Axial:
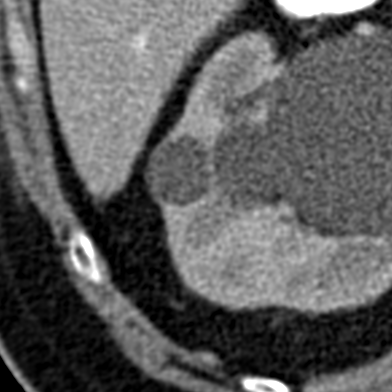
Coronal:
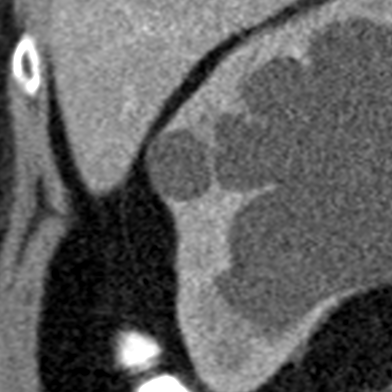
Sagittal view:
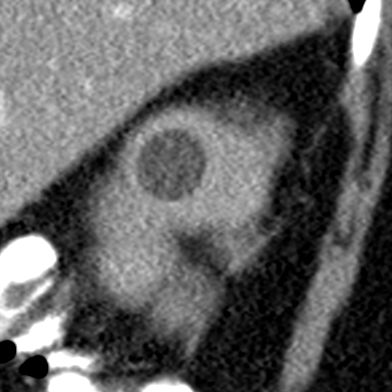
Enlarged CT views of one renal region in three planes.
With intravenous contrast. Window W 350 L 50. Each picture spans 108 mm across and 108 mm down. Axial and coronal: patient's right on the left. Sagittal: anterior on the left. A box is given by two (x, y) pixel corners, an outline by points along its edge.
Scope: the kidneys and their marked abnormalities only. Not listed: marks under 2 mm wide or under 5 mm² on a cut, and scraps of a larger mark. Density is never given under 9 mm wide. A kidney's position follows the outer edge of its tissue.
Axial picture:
Right kidney tissue: outline (249, 34) (264, 36) (272, 43) (276, 54) (278, 75) (275, 81) (260, 86) (250, 93) (222, 120) (218, 136) (220, 181) (234, 198) (248, 207) (267, 213) (277, 222) (294, 223) (306, 231) (316, 231) (338, 240) (350, 240) (371, 233) (391, 232) (391, 282) (380, 294) (363, 302) (341, 309) (231, 309) (226, 305) (209, 300) (187, 284) (182, 279) (171, 255) (165, 214) (161, 212) (160, 205) (169, 203) (185, 206) (190, 204) (208, 193) (211, 181) (209, 157) (203, 145) (196, 138) (187, 135) (178, 139) (173, 139) (171, 136) (174, 129) (181, 125) (182, 116) (193, 92) (193, 87) (206, 63) (226, 43) (238, 36), cut through its mid portion.
| Finding | Site and notes | Size | Density | Location |
|---|---|---|---|---|
| abnormality, right kidney | anterolateral part | 21 by 19 mm | mean about 5 HU, close to water in density | outline (185, 135) (197, 138) (207, 149) (211, 178) (208, 194) (186, 206) (169, 203) (160, 204) (152, 193) (149, 178) (152, 154) (166, 137) (177, 139) |
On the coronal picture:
Right kidney tissue: outline (330, 0) (391, 0) (391, 27) (361, 15) (328, 25) (319, 31) (305, 49) (287, 54) (283, 59) (266, 68) (244, 92) (220, 130) (215, 153) (224, 176) (241, 193) (245, 203) (234, 225) (230, 248) (210, 285) (224, 304) (271, 326) (285, 325) (322, 302) (332, 301) (333, 305) (313, 328) (295, 356) (261, 386) (249, 391) (220, 391) (202, 377) (184, 338) (179, 318) (179, 235) (166, 204) (166, 199) (169, 197) (187, 202) (200, 197) (209, 189) (213, 180) (209, 166) (210, 151) (207, 144) (191, 131) (181, 130) (169, 134) (166, 128) (191, 102) (214, 68) (249, 36) (307, 15) (cut off by the picture's edge).
| Finding | Site and notes | Size | Density | Location |
|---|---|---|---|---|
| abnormality, right kidney | - | 20 by 19 mm | - | outline (180, 130) (190, 130) (205, 140) (210, 150) (209, 164) (213, 176) (209, 190) (201, 197) (188, 202) (162, 196) (154, 185) (149, 165) (149, 151) (153, 141) (158, 137) |
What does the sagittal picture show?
Right kidney tissue: (90, 105)-(285, 326).
| Finding | Site and notes | Size | Density | Location |
|---|---|---|---|---|
| abnormality, right kidney | anterior part | 20 by 19 mm | - | outline (168, 130) (187, 131) (197, 138) (207, 159) (200, 184) (190, 195) (176, 201) (159, 199) (145, 191) (137, 173) (138, 157) (147, 141) |
The abnormality at (147, 133)-(213, 208) (axial), (147, 128)-(215, 204) (coronal) and (135, 128)-(209, 203) (sagittal) is one and the same: right kidney, anterolateral part, at the junction of the lower pole and mid portion, transverse 18 mm, AP 20 mm, craniocaudal 20 mm.